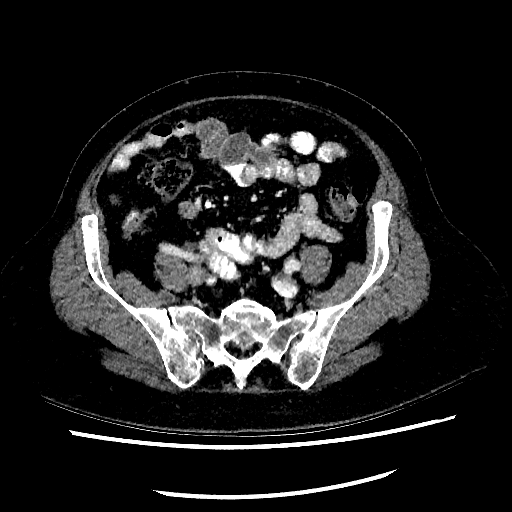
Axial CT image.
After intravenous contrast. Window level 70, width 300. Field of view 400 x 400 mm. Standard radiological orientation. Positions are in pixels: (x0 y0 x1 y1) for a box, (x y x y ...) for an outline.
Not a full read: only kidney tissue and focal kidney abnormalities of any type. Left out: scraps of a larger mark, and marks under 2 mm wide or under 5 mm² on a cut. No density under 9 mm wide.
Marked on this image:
This slice is about 5 cm below the level of the kidneys and shows no kidney.